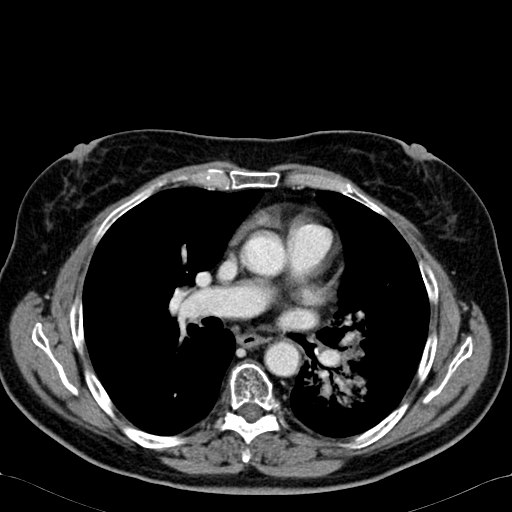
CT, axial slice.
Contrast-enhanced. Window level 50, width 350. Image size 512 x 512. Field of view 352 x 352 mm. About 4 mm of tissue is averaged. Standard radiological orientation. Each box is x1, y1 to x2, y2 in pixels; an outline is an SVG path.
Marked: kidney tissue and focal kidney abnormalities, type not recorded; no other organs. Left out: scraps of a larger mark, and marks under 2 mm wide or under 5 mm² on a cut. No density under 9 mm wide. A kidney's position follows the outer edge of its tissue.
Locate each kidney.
The slice lies above the level of the kidney, by about 14 cm; no kidney tissue is cut.
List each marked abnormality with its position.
None.